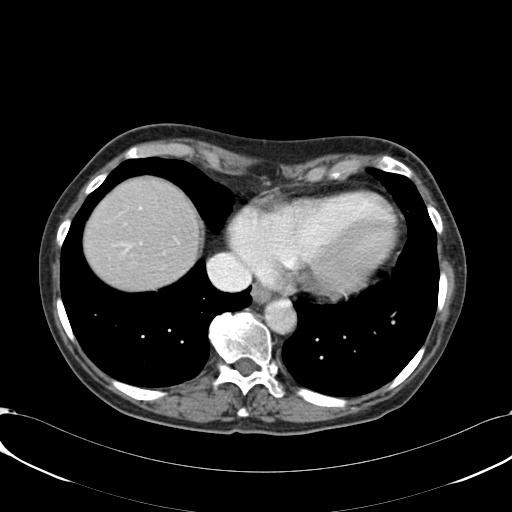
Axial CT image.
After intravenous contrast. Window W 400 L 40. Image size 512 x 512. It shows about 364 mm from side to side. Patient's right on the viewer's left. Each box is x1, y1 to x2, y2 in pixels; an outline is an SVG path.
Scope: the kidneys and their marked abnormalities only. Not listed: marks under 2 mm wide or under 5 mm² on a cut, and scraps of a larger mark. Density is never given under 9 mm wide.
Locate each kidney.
The slice lies above the level of the kidneys, by about 8 cm; no kidney tissue is cut.
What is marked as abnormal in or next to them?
None.